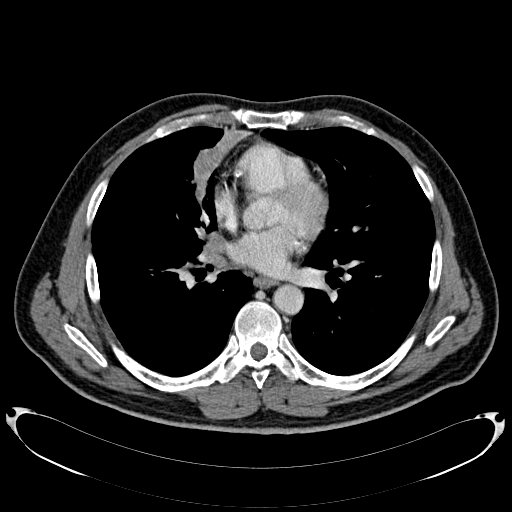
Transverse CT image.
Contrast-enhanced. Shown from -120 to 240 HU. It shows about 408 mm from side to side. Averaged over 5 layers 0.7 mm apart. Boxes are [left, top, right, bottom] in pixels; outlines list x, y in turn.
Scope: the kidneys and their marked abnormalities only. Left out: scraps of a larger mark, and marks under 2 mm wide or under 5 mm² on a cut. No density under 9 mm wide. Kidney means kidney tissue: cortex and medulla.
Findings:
The slice lies above the level of the kidneys, by about 15 cm; no kidney tissue is cut.